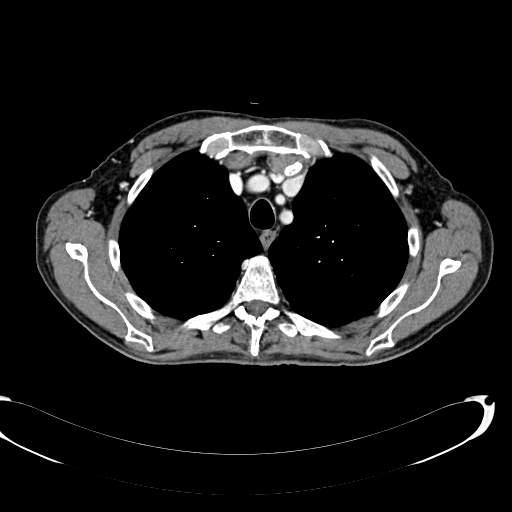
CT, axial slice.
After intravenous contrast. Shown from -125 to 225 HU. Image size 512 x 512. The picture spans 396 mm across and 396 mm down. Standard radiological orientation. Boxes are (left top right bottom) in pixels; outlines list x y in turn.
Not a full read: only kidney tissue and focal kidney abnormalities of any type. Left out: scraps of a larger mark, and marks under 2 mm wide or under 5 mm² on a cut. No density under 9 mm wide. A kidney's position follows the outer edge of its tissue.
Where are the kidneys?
This slice is about 21 cm above the level of the kidney and shows no kidney.
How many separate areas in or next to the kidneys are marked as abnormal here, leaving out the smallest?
None.